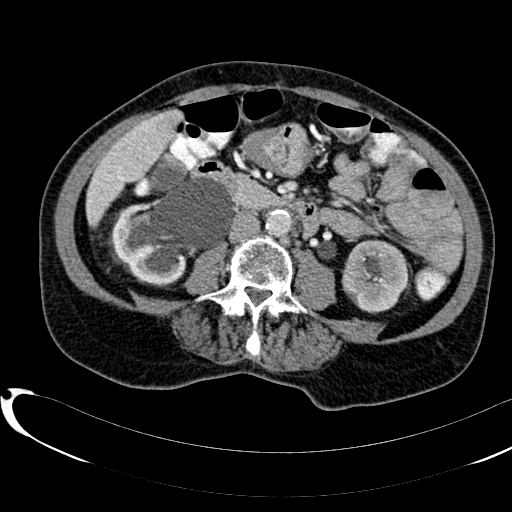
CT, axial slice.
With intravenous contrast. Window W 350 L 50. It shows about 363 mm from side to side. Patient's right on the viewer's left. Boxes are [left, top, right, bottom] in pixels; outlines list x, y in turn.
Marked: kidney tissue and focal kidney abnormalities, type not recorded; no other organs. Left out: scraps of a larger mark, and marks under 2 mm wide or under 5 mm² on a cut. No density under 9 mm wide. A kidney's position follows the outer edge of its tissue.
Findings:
Right kidney tissue: [111, 203, 188, 287]. The left renal parenchyma is at [341, 238, 411, 315], cut through its lower third.
No focal abnormality is marked in either kidney on this image.